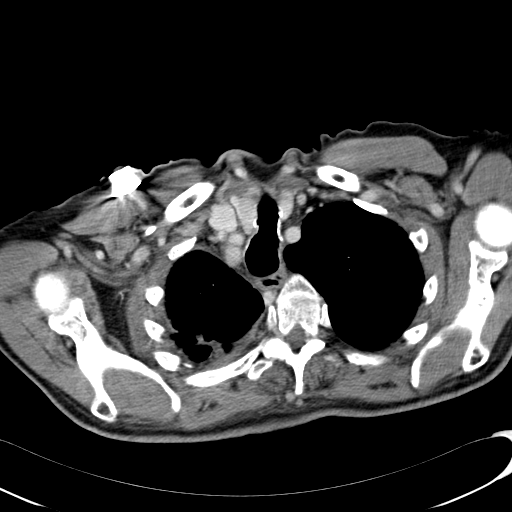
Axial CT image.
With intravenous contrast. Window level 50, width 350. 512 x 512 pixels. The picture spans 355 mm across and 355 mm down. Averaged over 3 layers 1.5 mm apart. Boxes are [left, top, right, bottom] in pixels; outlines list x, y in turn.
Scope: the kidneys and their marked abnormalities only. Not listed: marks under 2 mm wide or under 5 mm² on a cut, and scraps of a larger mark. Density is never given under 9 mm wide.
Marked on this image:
No kidney is on this slice, which lies roughly 23 cm above the level of the kidneys.